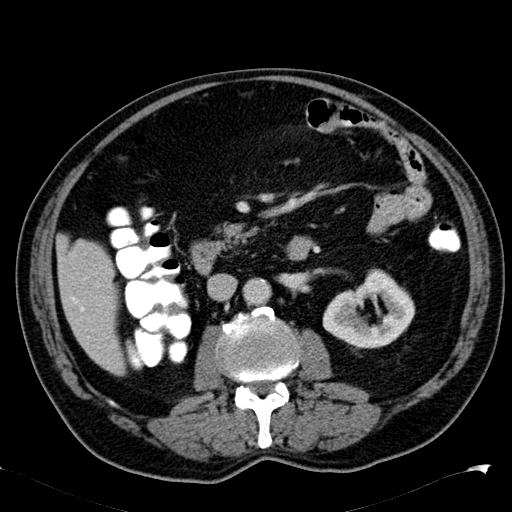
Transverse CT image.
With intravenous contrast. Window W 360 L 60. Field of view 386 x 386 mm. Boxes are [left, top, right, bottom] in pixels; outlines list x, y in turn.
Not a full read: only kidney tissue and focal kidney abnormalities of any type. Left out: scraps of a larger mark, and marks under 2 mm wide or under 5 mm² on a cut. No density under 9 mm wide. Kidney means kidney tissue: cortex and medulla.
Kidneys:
There is no right kidney. The left renal parenchyma is at [321, 267, 417, 350].
No lesion is recorded in the left kidney on this cut.